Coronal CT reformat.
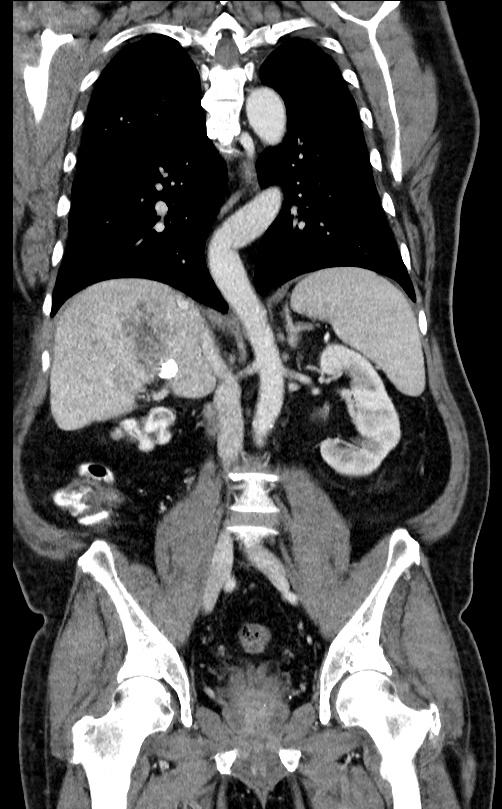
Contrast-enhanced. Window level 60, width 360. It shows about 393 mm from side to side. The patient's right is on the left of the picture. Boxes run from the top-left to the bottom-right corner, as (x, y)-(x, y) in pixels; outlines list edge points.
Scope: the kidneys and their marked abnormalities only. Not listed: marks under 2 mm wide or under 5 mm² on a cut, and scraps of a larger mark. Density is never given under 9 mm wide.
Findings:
The right kidney is absent. The left renal parenchyma is at (319, 344)-(402, 476).
The left kidney shows no marked abnormality here.